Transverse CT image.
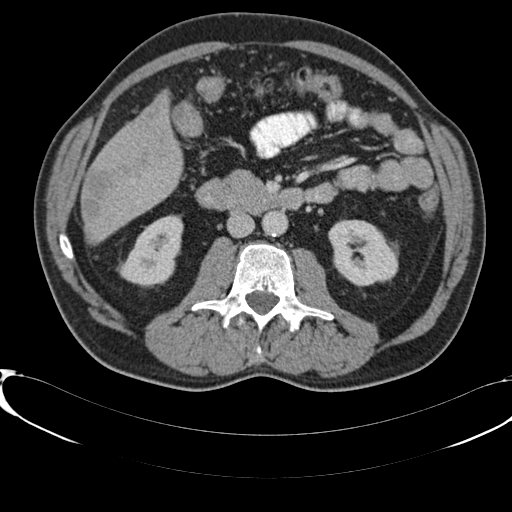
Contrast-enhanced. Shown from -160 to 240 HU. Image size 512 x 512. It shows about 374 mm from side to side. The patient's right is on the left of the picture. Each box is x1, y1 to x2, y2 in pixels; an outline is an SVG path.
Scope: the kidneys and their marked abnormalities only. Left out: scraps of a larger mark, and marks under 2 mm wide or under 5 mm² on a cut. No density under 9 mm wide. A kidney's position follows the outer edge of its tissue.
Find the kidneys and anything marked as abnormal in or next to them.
Right kidney x1=120 y1=214 x2=185 y2=288, cut through its lower third. The left renal parenchyma is at x1=327 y1=218 x2=400 y2=288, at the level of its lower third.
No focal abnormality is marked in either kidney on this image.